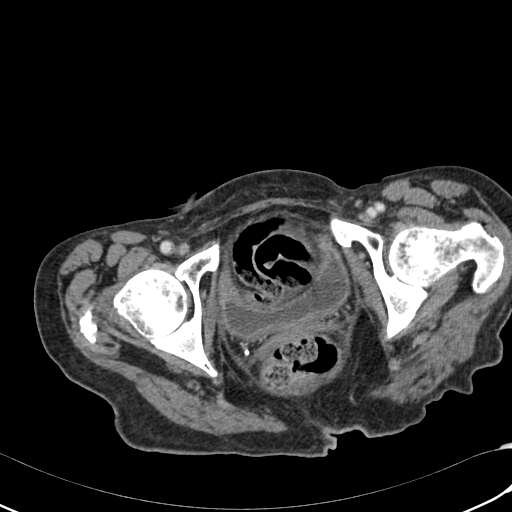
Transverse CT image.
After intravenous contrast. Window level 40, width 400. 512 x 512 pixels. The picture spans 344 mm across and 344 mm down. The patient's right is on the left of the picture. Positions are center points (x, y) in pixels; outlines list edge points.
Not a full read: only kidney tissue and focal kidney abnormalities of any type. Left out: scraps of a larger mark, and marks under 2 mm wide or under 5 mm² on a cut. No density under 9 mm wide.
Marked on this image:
This slice is about 17 cm below the level of the kidneys and shows no kidney.